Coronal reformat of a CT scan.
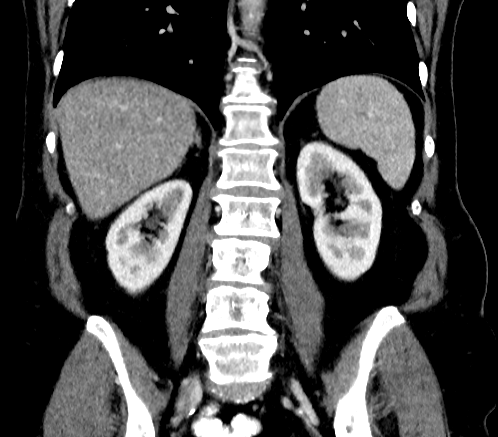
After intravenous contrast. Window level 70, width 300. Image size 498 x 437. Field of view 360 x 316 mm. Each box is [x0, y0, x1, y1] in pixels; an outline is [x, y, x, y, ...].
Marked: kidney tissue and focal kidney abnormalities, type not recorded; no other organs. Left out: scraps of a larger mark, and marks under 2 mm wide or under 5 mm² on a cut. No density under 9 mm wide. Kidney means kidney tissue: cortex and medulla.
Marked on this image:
The right renal parenchyma is at [104, 178, 194, 293]. Left kidney [295, 140, 384, 281].
No focal lesion is recorded in either kidney on this cut.